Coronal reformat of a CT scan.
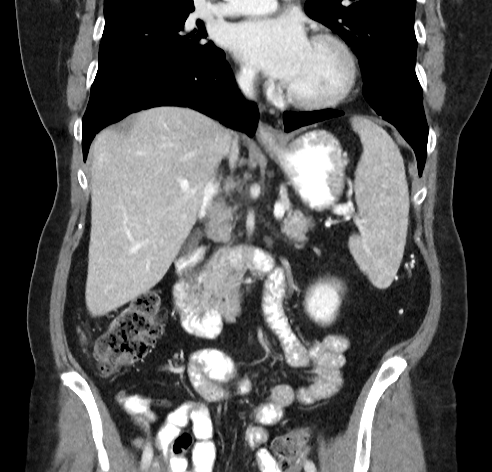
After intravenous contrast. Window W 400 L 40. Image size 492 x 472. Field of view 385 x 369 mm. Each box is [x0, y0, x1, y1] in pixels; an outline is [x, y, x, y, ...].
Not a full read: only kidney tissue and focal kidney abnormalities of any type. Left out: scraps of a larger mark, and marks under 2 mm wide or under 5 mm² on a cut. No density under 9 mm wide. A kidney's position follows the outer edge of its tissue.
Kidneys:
No right kidney on this image. The left renal parenchyma is at [303, 281, 344, 325].
No focal abnormality is marked in the left kidney on this image.